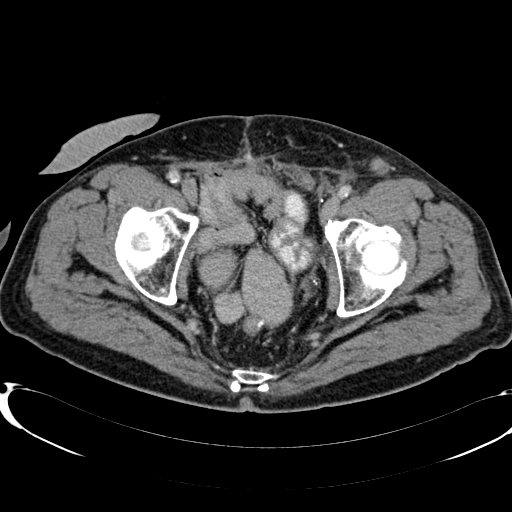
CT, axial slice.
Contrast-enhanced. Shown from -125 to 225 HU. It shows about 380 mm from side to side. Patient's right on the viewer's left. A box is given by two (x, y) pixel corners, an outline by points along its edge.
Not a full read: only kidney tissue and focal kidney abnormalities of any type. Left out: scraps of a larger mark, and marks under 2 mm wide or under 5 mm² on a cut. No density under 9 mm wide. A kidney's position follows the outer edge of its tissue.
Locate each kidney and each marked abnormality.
This slice is roughly 13 cm below the level of the kidney and shows no kidney.